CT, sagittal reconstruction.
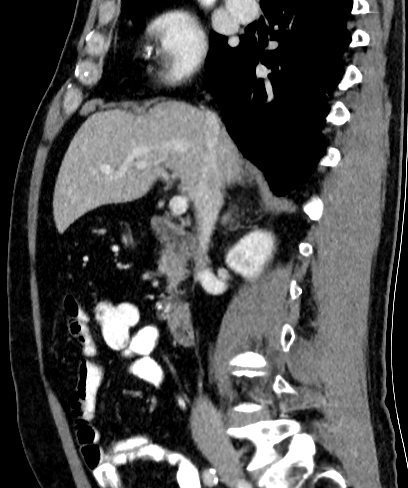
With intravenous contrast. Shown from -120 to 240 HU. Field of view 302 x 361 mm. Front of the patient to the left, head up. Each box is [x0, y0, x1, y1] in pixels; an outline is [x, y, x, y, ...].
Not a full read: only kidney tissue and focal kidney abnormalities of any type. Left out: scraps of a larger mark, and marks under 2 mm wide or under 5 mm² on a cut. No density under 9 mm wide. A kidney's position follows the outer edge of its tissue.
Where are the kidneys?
Right kidney tissue: [225, 230, 274, 279].
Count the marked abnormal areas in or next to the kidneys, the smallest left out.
None to list on this cut.